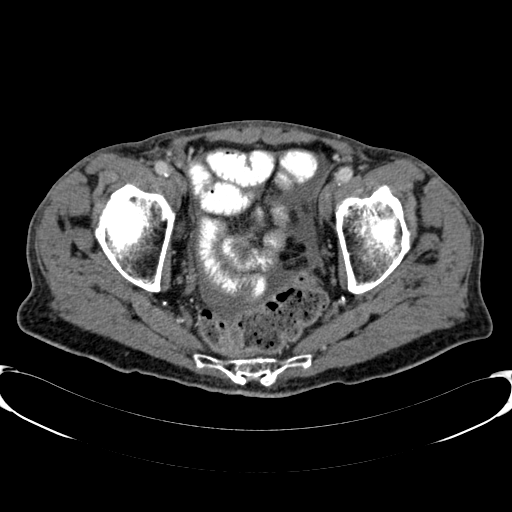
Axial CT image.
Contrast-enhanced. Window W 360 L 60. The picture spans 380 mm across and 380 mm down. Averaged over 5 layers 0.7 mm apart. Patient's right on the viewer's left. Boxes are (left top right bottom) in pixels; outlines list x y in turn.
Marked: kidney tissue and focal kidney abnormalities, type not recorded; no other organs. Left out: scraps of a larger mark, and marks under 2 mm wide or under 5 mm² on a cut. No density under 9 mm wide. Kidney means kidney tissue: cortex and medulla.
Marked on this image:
The slice lies below the level of the kidneys, by roughly 17 cm; no kidney tissue is cut.